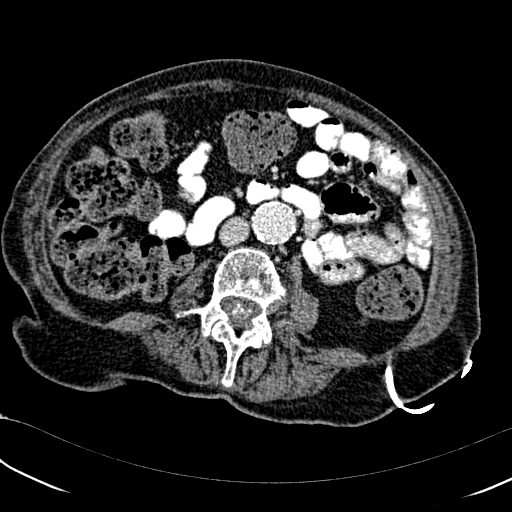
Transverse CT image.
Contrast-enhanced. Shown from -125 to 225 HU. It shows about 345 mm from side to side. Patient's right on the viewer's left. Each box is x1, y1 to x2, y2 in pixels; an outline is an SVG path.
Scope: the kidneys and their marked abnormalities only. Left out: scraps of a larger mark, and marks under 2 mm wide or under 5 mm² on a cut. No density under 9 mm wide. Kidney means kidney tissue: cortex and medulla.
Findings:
No right kidney on this image. No left kidney tissue is outlined on this cut, only the lesion.
Left renal lesion, at x1=357 y1=316 x2=369 y2=327; only its edge is cut here.